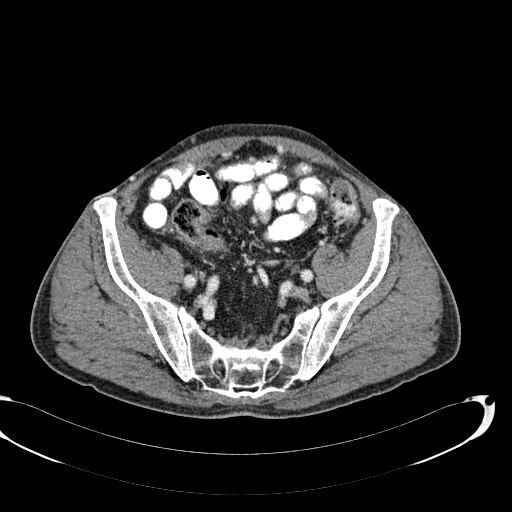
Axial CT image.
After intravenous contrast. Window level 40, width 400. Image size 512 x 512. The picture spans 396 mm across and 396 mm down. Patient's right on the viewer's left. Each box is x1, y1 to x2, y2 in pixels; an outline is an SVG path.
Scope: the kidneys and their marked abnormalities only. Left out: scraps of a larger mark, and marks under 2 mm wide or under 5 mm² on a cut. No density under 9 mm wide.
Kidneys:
This slice is roughly 9 cm below the level of the kidney and shows no kidney.